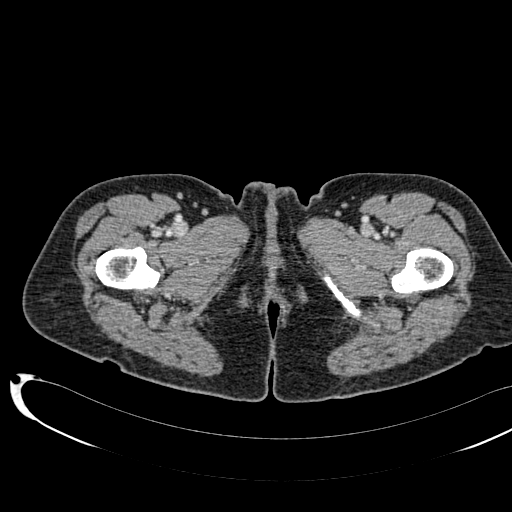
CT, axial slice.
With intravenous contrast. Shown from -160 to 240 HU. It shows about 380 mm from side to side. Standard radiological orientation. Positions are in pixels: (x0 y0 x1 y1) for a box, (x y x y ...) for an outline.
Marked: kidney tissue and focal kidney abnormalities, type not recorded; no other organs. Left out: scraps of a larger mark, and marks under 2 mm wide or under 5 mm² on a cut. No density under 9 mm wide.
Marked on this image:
No kidney is on this slice, which lies about 23 cm below the level of the kidneys.